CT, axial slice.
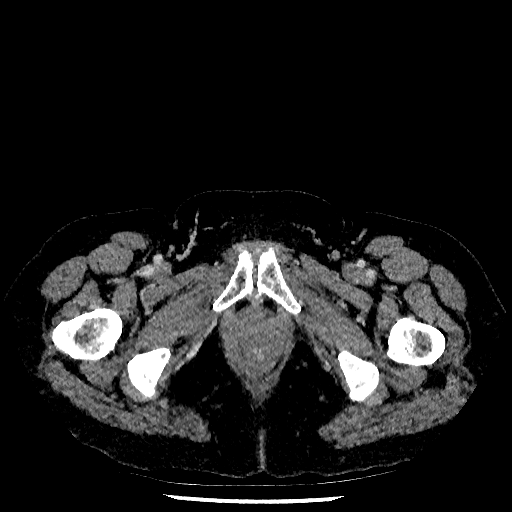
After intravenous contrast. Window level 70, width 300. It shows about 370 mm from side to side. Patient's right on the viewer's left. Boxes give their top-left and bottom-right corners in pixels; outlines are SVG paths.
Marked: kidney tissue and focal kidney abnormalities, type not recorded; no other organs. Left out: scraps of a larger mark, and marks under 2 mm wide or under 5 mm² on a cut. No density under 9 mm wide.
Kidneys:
The slice lies below the level of the kidneys, by roughly 18 cm; no kidney tissue is cut.